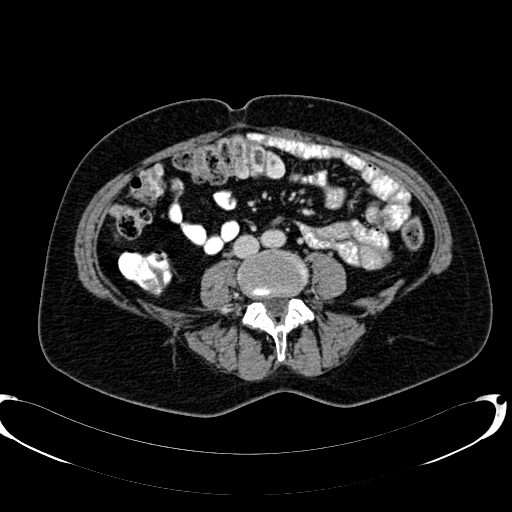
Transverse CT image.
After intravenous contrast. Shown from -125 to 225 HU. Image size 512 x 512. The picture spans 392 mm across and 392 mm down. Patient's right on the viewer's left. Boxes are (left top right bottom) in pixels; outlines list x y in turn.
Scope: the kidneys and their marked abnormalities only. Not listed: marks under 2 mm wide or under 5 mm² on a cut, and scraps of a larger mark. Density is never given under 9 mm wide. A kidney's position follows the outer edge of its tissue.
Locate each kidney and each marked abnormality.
The slice lies below the level of the kidneys, by less than 3 cm; no kidney tissue is cut.